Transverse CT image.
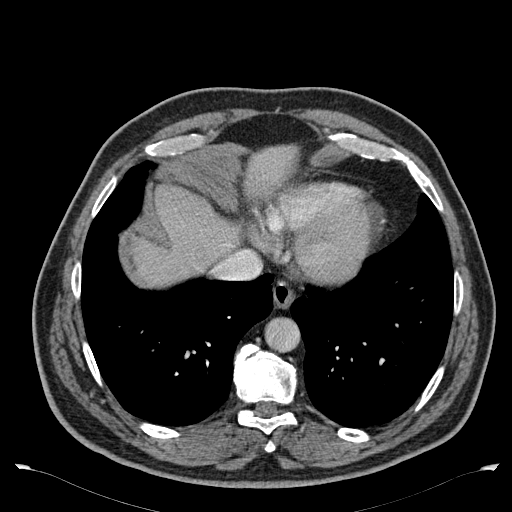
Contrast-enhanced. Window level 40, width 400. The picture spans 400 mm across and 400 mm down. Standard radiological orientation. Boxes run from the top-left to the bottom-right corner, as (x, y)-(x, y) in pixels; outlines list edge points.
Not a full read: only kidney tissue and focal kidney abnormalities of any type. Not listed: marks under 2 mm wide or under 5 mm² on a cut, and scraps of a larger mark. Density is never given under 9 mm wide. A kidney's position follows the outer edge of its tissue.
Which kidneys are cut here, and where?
The slice lies above the level of the kidneys, by about 6 cm; no kidney tissue is cut.
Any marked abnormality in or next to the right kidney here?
No.
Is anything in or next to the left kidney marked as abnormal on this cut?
No.